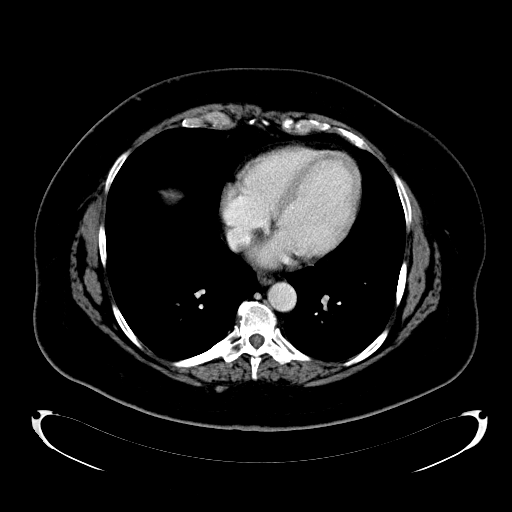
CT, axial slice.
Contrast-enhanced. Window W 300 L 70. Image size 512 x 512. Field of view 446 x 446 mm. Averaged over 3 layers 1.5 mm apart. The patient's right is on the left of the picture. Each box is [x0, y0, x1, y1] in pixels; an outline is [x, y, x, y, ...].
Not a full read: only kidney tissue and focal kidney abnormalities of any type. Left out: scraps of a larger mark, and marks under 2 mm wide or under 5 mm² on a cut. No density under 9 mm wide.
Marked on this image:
The slice lies above the level of the kidneys, by about 9 cm; no kidney tissue is cut.